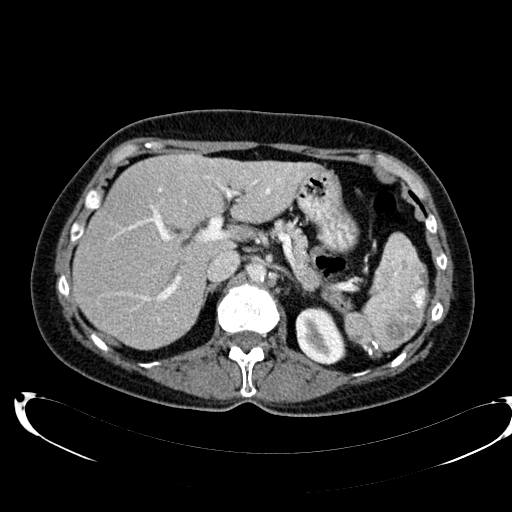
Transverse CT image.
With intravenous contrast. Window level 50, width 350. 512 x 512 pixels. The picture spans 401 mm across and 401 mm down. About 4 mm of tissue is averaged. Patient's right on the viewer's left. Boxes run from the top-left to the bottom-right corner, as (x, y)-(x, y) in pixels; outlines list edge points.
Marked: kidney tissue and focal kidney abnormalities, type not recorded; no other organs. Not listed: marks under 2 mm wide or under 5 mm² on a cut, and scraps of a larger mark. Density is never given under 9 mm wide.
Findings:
The right kidney is not seen on this cut. Left kidney tissue: outline (306, 311) (322, 312) (331, 318) (343, 342) (343, 354) (336, 362) (317, 362) (316, 360) (308, 356) (299, 345) (296, 335) (296, 321) (298, 316) (300, 317); the slice crosses its upper third.
No focal abnormality is marked in the left kidney on this image.